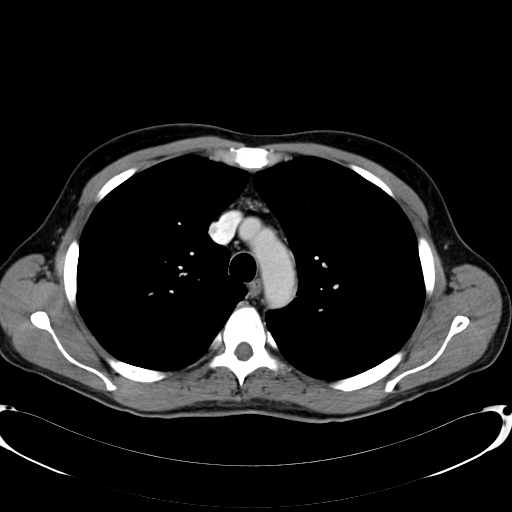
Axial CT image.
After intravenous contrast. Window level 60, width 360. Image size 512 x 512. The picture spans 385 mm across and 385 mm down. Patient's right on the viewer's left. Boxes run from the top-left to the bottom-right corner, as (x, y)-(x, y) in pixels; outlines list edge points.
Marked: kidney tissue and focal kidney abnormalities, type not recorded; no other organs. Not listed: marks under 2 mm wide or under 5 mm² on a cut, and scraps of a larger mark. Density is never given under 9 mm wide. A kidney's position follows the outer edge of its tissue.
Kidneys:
The slice lies above the level of the kidneys, by about 23 cm; no kidney tissue is cut.